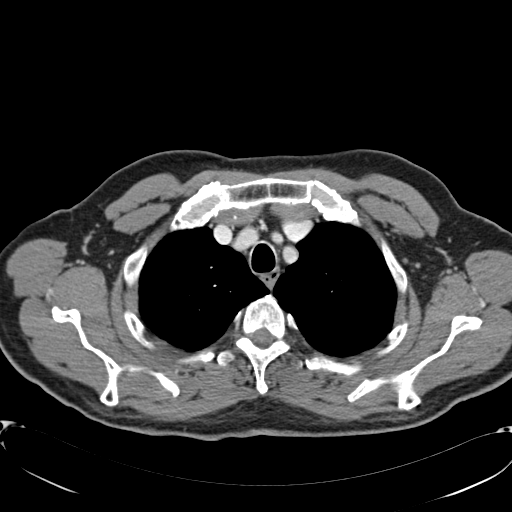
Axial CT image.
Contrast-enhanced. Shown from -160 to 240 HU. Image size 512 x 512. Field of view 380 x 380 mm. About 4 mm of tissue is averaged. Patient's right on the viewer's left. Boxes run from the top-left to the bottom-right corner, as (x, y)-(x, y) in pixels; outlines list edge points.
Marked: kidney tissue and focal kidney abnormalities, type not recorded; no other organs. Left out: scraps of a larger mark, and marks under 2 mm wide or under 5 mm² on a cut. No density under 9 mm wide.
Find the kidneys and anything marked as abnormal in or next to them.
No kidney is on this slice, which lies about 23 cm above the level of the kidney.